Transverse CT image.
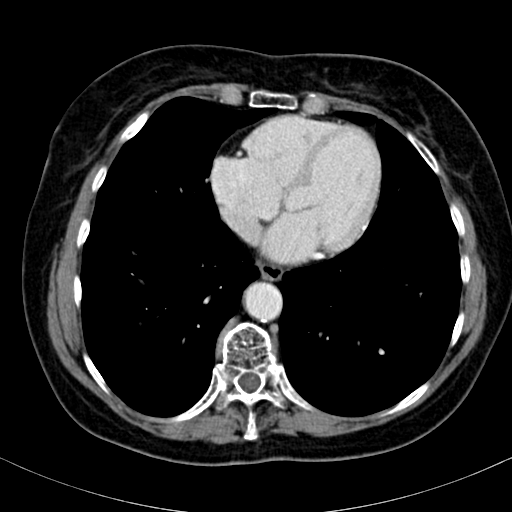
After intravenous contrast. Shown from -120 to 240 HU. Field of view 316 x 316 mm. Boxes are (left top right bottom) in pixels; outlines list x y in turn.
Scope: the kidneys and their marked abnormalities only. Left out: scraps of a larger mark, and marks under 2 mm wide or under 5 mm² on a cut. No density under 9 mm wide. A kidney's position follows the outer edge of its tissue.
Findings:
This slice is roughly 3 cm above the level of the kidneys and shows no kidney.